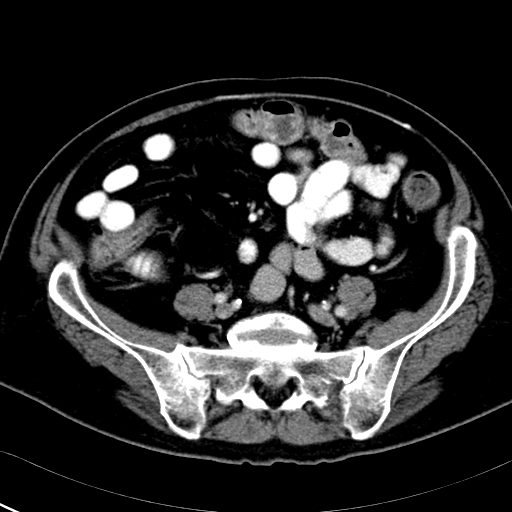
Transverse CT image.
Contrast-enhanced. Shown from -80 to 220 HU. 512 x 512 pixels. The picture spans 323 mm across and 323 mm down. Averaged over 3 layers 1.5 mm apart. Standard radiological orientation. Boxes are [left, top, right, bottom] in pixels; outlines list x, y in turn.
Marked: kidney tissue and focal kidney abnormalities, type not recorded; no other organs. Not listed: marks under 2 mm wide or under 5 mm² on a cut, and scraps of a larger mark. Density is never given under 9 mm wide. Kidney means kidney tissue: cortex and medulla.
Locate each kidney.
The slice lies below the level of the kidneys, by roughly 6 cm; no kidney tissue is cut.
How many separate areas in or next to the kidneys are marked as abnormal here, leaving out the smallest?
None.